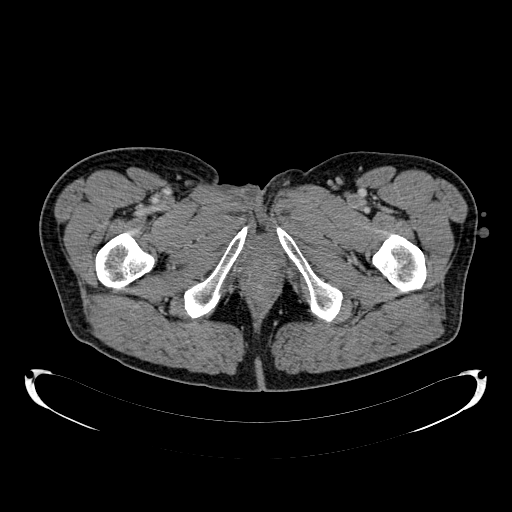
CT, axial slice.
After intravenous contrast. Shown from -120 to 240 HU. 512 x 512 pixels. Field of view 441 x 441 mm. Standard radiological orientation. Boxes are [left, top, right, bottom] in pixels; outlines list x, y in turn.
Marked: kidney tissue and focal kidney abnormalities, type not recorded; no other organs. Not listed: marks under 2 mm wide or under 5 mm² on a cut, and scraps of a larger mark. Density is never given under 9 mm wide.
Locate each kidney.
The slice lies below the level of the kidneys, by roughly 21 cm; no kidney tissue is cut.
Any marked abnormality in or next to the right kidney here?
No.
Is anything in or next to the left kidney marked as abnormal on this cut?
No.